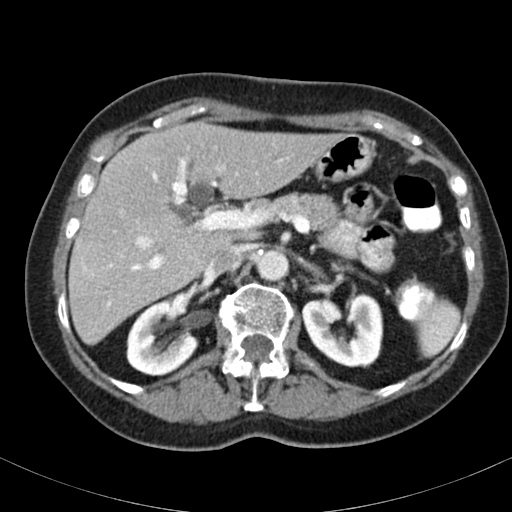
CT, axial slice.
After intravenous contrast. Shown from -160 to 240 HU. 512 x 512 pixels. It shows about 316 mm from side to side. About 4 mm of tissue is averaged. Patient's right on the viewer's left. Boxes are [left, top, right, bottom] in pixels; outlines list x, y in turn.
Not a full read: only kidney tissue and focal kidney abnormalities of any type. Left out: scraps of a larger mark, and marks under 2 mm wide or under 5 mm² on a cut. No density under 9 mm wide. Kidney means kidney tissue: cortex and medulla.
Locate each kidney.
Right kidney tissue: outline [160, 303, 170, 303, 173, 307, 173, 311, 171, 315, 166, 314, 160, 319, 159, 326, 156, 328, 156, 331, 154, 332, 154, 344, 159, 345, 163, 348, 166, 348, 169, 346, 170, 343, 174, 342, 175, 340, 180, 339, 185, 335, 191, 335, 196, 340, 196, 350, 194, 351, 193, 355, 183, 365, 174, 369, 170, 373, 166, 373, 163, 375, 150, 375, 143, 373, 142, 371, 138, 371, 127, 360, 127, 338, 129, 338, 129, 333, 133, 328, 134, 322, 138, 320, 139, 316, 145, 313, 147, 309, 150, 309, 152, 306, 159, 305], cut through its interpolar region. Left kidney tissue: outline [360, 295, 366, 295, 367, 297, 373, 298, 378, 303, 379, 310, 381, 311, 382, 322, 381, 348, 379, 349, 378, 358, 371, 365, 342, 365, 341, 363, 329, 358, 325, 353, 322, 353, 314, 345, 313, 341, 309, 337, 308, 332, 306, 331, 305, 320, 303, 319, 303, 308, 309, 301, 327, 300, 334, 303, 339, 308, 340, 318, 336, 319, 332, 323, 331, 331, 335, 335, 336, 339, 342, 339, 344, 342, 347, 343, 350, 340, 354, 339, 356, 336, 355, 325, 352, 322, 348, 321, 348, 315, 350, 313, 350, 301, 353, 298, 359, 297].
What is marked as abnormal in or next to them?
The left kidney shows no marked lesion here.